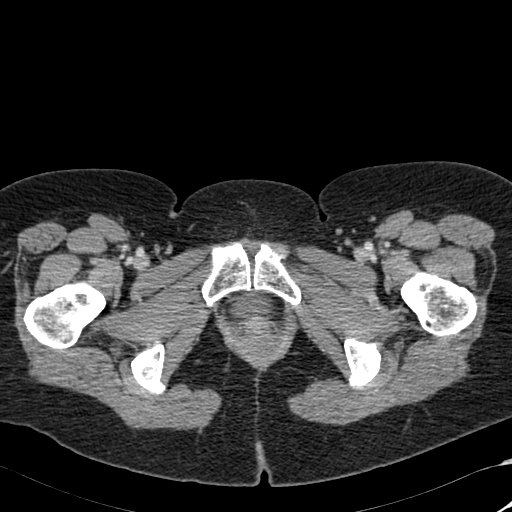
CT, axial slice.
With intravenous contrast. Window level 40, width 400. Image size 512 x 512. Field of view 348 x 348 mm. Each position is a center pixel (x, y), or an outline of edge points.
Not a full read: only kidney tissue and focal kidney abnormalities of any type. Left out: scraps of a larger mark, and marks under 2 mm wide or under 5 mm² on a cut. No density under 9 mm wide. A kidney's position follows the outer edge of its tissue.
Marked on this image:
No kidney is on this slice, which lies roughly 17 cm below the level of the kidneys.